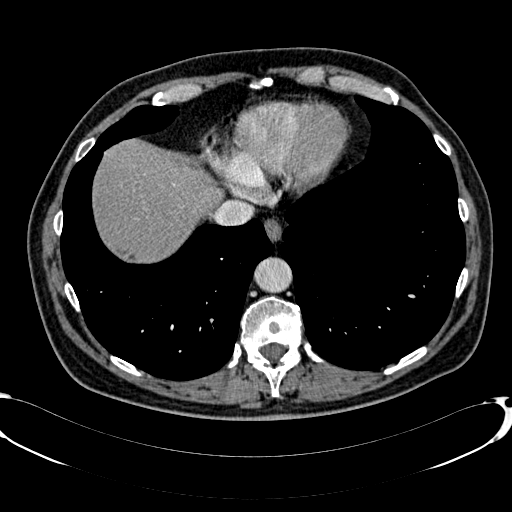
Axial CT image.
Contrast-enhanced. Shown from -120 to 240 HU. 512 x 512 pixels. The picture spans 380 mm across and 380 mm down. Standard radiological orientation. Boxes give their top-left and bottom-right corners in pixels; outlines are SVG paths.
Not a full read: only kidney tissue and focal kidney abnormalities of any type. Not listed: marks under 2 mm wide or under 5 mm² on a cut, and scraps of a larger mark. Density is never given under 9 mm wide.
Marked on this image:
No kidney is on this slice, which lies roughly 3 cm above the level of the kidneys.